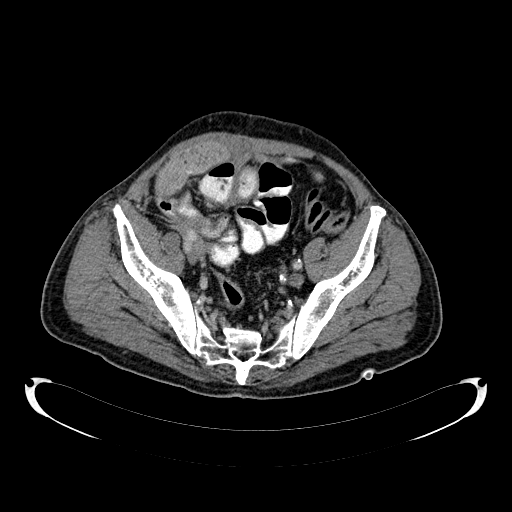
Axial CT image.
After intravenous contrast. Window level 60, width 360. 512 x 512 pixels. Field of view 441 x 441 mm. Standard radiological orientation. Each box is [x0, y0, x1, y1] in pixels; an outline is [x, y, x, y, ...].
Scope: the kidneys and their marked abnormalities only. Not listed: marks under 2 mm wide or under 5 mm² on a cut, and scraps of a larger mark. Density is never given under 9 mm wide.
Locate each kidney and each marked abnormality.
The slice lies below the level of the kidneys, by roughly 6 cm; no kidney tissue is cut.